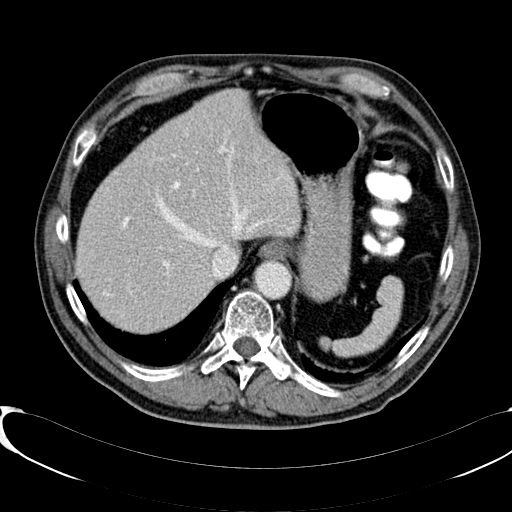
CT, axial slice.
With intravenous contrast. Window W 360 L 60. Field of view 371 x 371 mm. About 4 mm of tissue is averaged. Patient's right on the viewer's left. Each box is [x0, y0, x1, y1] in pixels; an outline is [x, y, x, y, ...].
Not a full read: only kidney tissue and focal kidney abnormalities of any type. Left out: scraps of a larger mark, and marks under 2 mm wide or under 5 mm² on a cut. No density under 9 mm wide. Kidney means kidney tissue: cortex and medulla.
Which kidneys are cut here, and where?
No kidney is on this slice, which lies about 5 cm above the level of the kidneys.
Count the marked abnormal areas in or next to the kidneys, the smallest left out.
None.